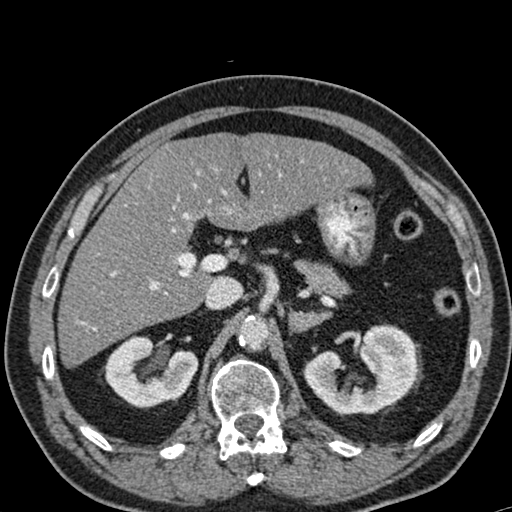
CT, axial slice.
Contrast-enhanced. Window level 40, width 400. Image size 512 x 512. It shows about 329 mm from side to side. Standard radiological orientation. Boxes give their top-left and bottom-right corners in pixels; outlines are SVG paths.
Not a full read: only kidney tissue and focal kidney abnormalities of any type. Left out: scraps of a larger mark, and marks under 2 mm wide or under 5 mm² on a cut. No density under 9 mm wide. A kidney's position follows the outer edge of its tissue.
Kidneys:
Right kidney x1=105 y1=336 x2=199 y2=409. The left renal parenchyma is at x1=303 y1=325 x2=419 y2=415.
No focal abnormality is marked in either kidney on this image.